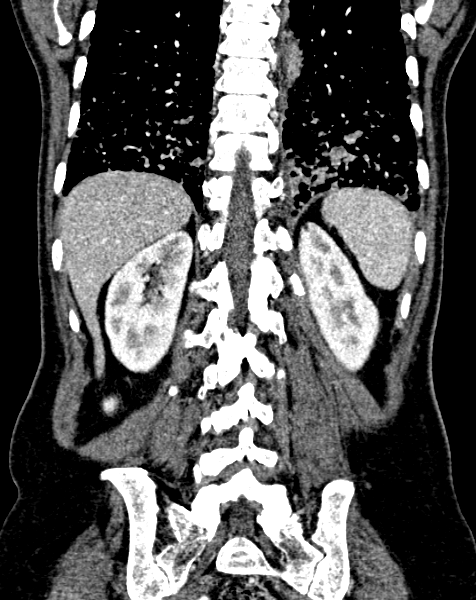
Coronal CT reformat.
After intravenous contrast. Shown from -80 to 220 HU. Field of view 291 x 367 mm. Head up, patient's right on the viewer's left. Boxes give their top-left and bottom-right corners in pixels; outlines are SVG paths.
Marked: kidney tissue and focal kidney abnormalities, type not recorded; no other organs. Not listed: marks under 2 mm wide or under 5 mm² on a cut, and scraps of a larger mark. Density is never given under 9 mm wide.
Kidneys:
Right kidney tissue: x1=102 y1=229 x2=194 y2=374. Left kidney tissue: x1=299 y1=221 x2=381 y2=374.
Focal abnormality of the left kidney, upper third, 5 x 3 mm, at x1=302 y1=224 x2=311 y2=233.
The right kidney shows no marked focal abnormality here.